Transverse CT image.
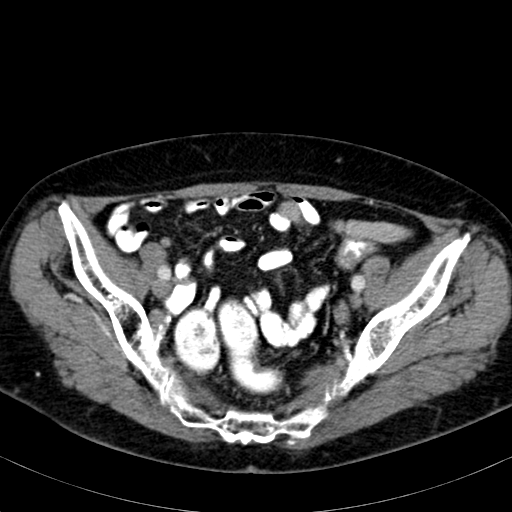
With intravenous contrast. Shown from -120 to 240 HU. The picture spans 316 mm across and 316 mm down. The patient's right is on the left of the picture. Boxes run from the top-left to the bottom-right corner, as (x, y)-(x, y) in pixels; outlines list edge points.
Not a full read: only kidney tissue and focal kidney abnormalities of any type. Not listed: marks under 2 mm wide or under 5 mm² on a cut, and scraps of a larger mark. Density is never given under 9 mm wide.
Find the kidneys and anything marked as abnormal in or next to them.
The slice lies below the level of the kidneys, by roughly 12 cm; no kidney tissue is cut.